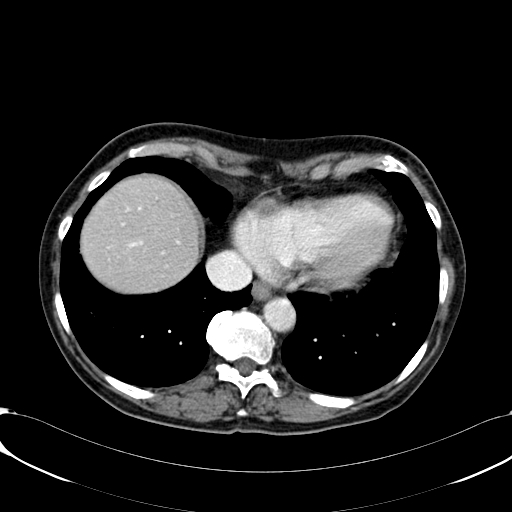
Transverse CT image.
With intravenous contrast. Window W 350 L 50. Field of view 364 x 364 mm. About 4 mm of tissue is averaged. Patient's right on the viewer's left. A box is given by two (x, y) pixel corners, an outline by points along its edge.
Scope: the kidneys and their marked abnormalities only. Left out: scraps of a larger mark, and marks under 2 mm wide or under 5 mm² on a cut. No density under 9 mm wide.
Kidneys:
The slice lies above the level of the kidneys, by roughly 7 cm; no kidney tissue is cut.